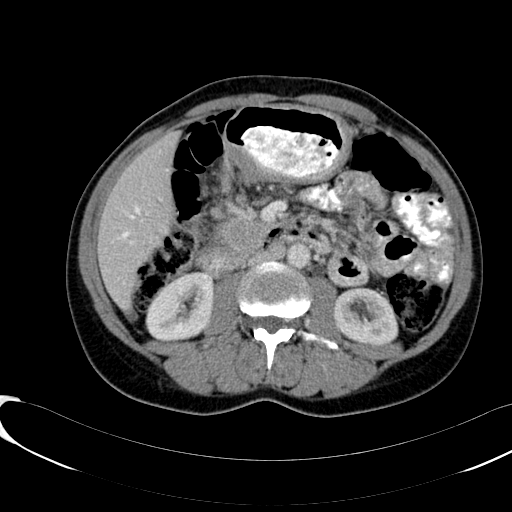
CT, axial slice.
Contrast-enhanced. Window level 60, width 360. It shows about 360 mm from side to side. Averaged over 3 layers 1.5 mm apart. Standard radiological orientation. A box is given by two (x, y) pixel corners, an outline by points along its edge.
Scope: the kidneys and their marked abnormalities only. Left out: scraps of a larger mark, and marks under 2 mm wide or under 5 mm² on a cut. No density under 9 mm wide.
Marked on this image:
The right renal parenchyma is at (144, 271)-(215, 342). The left renal parenchyma is at (334, 287)-(400, 346), at the level of its lower pole.
No focal abnormality is marked in the right kidney on this image.